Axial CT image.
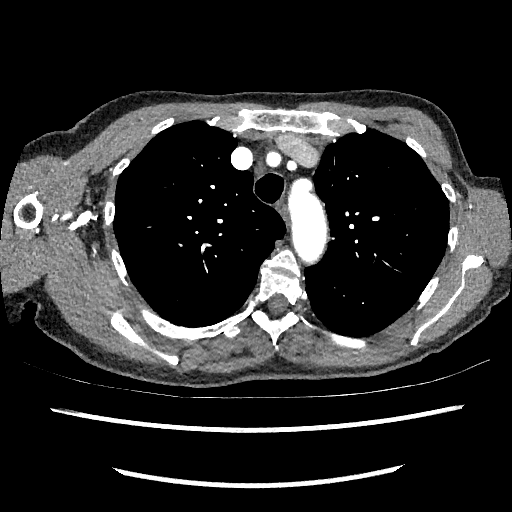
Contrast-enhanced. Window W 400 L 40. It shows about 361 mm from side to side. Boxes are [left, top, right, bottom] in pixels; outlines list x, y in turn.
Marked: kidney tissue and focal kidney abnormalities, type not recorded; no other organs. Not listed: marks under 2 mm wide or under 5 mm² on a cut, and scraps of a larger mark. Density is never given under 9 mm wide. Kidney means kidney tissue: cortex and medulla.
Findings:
This slice is about 16 cm above the level of the kidneys and shows no kidney.